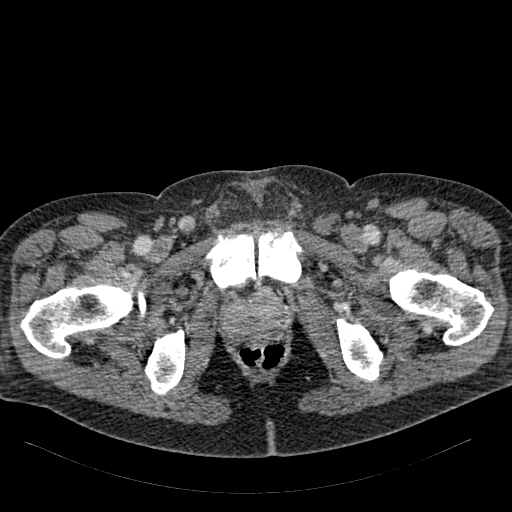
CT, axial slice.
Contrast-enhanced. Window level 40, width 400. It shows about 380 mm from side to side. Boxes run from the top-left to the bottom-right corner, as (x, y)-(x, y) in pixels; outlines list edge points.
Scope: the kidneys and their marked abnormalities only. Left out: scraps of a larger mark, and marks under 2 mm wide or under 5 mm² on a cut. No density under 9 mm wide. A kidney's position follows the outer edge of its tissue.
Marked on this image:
The slice lies below the level of the kidneys, by about 19 cm; no kidney tissue is cut.